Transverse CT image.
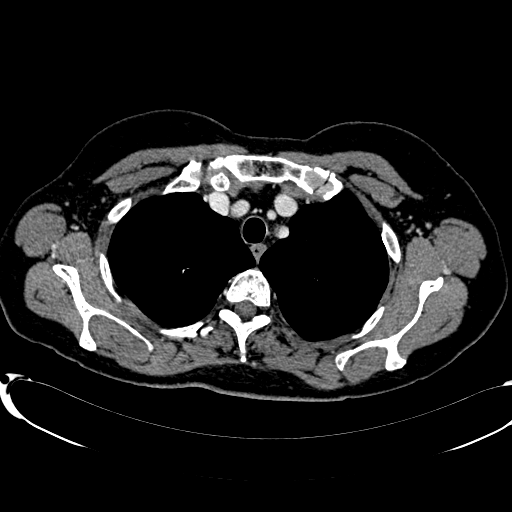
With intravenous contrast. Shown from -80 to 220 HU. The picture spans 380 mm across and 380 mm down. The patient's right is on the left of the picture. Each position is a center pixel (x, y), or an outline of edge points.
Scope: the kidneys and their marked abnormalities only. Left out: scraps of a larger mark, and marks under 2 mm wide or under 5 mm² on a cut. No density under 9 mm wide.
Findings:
No kidney is on this slice, which lies about 25 cm above the level of the kidneys.